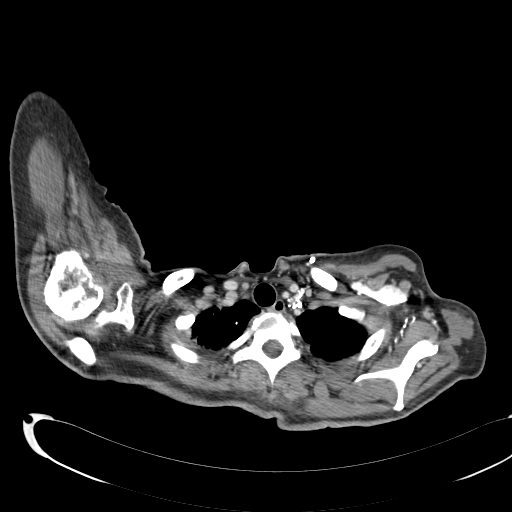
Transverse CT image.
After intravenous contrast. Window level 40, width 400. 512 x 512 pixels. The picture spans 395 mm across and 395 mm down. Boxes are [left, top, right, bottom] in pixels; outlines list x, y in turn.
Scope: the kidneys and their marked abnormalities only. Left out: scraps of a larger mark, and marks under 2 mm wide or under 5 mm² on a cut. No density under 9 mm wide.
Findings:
No kidney is on this slice, which lies about 21 cm above the level of the kidneys.